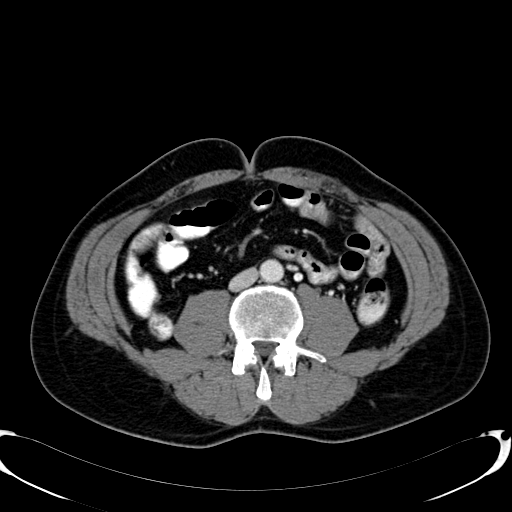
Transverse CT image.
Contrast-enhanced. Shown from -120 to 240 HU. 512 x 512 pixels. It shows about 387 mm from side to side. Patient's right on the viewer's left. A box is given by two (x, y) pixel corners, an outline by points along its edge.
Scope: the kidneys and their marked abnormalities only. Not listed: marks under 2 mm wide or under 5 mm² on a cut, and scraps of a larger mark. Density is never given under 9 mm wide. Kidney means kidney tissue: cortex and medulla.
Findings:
The slice lies below the level of the kidney, by roughly 4 cm; no kidney tissue is cut.